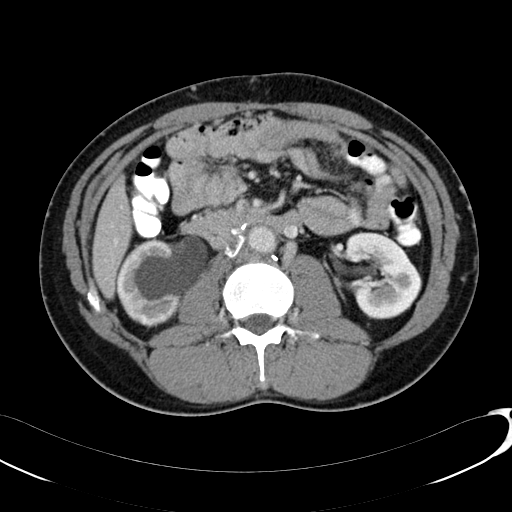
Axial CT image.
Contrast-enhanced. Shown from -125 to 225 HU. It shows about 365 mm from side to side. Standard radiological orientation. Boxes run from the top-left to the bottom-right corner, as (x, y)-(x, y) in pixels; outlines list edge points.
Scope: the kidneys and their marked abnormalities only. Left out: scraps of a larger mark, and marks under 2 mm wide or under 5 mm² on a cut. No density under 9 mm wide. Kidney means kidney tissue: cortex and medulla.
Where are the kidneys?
Right kidney (115, 238)-(180, 329). The left renal parenchyma is at (344, 231)-(424, 320).
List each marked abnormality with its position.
No focal lesion is recorded in either kidney on this cut.